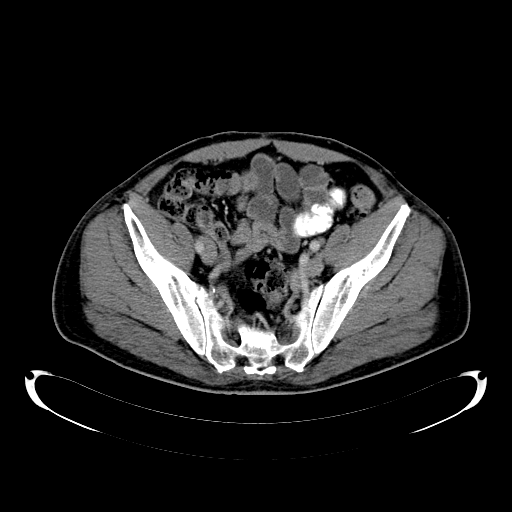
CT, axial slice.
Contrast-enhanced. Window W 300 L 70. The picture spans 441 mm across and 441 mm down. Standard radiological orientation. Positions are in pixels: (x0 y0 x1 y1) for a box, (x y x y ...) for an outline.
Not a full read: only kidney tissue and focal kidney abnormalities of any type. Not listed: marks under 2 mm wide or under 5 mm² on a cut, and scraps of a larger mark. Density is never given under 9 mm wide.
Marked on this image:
This slice is roughly 9 cm below the level of the kidneys and shows no kidney.